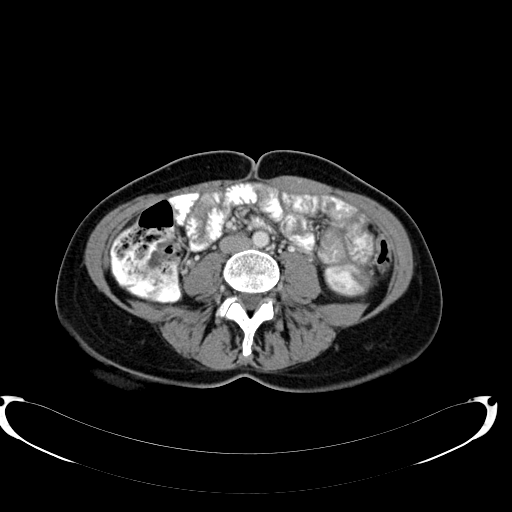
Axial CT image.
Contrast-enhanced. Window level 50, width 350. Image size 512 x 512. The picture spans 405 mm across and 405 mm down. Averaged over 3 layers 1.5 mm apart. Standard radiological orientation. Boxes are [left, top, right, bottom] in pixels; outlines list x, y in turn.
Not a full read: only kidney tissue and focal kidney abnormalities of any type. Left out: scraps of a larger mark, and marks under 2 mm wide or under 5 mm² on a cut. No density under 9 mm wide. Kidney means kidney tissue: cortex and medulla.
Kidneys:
The slice lies below the level of the kidney, by less than 3 cm; no kidney tissue is cut.